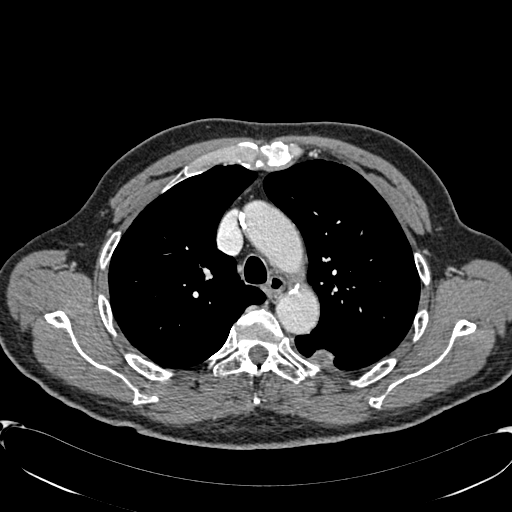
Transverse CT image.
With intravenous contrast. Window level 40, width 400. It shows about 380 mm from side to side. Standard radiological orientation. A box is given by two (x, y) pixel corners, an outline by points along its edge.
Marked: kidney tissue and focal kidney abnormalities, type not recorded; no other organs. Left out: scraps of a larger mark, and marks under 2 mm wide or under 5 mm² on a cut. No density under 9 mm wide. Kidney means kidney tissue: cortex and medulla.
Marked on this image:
This slice is roughly 19 cm above the level of the kidney and shows no kidney.